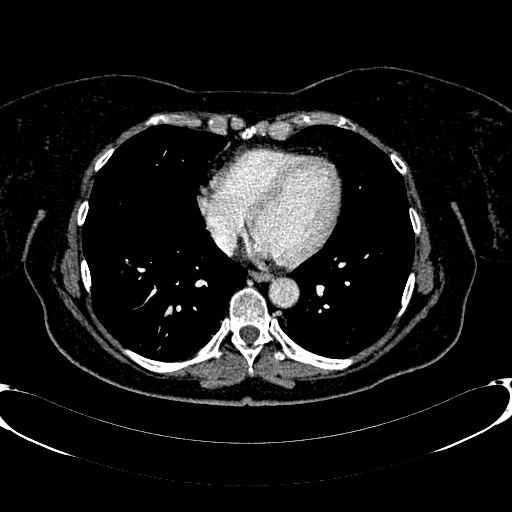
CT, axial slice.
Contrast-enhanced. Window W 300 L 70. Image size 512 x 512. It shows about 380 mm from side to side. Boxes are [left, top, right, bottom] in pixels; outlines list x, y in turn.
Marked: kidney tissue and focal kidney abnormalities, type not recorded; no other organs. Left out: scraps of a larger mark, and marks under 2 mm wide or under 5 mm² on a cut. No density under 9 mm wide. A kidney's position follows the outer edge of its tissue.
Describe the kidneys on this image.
This slice is about 10 cm above the level of the kidney and shows no kidney.